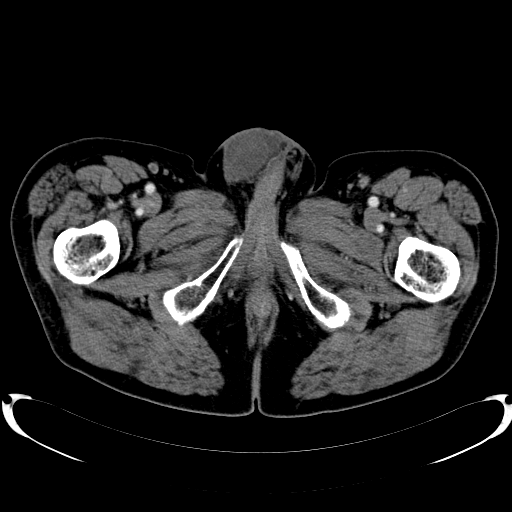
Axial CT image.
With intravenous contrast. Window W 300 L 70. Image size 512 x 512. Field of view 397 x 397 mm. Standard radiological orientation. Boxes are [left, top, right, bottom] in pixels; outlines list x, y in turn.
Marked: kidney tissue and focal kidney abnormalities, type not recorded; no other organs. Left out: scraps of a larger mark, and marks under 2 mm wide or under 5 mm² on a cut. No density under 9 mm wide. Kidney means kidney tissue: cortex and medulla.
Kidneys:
This slice is about 22 cm below the level of the kidneys and shows no kidney.